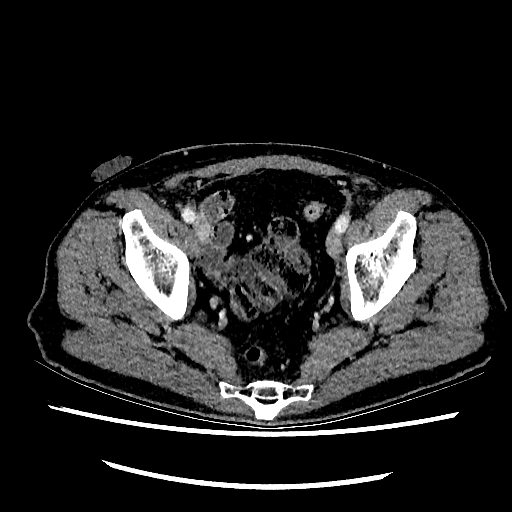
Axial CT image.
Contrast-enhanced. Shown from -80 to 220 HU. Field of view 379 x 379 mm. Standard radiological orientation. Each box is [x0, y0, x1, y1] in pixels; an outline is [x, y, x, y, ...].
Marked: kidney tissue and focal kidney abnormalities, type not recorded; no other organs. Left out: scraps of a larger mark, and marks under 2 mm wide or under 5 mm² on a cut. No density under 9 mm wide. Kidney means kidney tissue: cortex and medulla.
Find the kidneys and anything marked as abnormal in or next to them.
The slice lies below the level of the kidneys, by roughly 14 cm; no kidney tissue is cut.